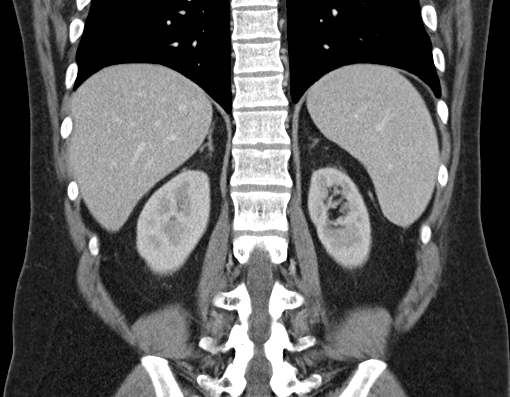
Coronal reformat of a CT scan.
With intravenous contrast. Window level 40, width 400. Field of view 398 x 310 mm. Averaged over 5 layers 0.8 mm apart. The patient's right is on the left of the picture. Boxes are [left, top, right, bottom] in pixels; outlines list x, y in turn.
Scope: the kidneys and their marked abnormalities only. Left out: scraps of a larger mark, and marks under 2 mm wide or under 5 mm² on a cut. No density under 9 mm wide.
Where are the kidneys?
Right kidney tissue: outline [186, 170, 199, 170, 204, 172, 208, 177, 208, 220, 202, 235, 185, 261, 176, 269, 163, 273, 155, 271, 139, 252, 138, 221, 141, 211, 154, 193, 180, 172]. Left kidney tissue: outline [328, 167, 336, 167, 342, 170, 354, 182, 363, 198, 369, 215, 369, 223, 371, 230, 370, 251, 367, 259, 360, 266, 350, 268, 342, 265, 332, 257, 319, 238, 317, 234, 317, 229, 310, 216, 308, 199, 313, 173, 315, 170].
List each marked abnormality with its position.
No focal abnormality is marked in either kidney on this image.